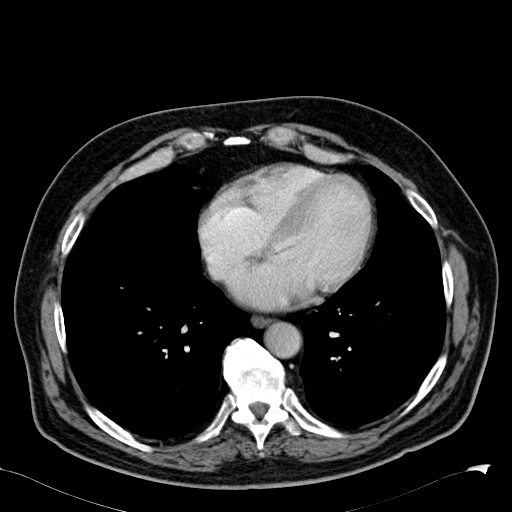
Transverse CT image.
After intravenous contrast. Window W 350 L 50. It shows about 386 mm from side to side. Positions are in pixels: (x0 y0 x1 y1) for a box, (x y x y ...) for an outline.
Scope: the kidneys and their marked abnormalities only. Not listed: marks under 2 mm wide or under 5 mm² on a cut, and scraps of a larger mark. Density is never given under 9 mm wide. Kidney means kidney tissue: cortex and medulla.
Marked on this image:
This slice is roughly 12 cm above the level of the kidney and shows no kidney.